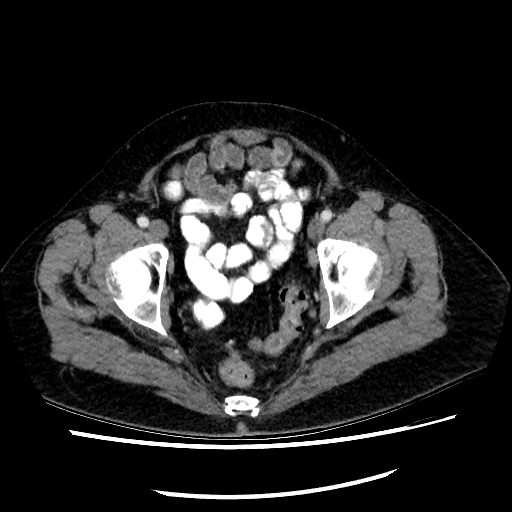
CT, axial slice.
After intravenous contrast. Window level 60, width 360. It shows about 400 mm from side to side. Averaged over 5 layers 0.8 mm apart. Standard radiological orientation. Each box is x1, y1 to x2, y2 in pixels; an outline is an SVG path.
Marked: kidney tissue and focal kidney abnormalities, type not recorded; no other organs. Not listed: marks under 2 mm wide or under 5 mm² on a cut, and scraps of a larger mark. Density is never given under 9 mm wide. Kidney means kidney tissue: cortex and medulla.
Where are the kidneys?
No kidney is on this slice, which lies roughly 12 cm below the level of the kidneys.
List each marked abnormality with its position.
None.